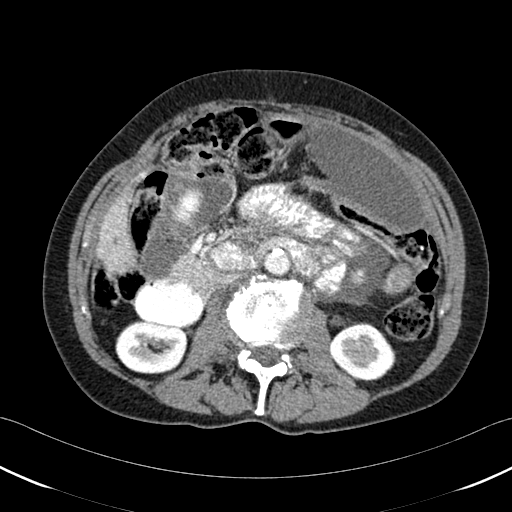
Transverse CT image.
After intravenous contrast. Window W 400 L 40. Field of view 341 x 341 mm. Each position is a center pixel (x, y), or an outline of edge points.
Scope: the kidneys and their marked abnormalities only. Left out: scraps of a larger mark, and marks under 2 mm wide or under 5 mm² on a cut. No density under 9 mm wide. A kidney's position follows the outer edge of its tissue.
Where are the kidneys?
Right kidney tissue: outline (138, 322) (145, 322) (148, 324) (163, 327) (175, 327) (180, 329) (179, 331) (186, 337) (186, 349) (178, 365) (163, 372) (143, 372) (130, 368) (117, 356) (116, 340) (118, 336) (128, 328) (133, 325) (136, 325) (136, 323). Left kidney tissue: outline (356, 324) (369, 324) (370, 326) (375, 327) (386, 339) (387, 343) (390, 345) (393, 353) (395, 354) (395, 362) (393, 363) (392, 368) (377, 380) (362, 380) (361, 378) (356, 378) (353, 375) (348, 374) (344, 369) (342, 369) (339, 366) (330, 350) (333, 339) (338, 333) (346, 329) (347, 327) (355, 326); the slice crosses its lower pole.
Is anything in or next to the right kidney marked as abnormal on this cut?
No. No lesion is recorded in the right kidney on this cut.
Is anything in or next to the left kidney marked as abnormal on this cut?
No. No focal abnormality is marked in the left kidney on this image.